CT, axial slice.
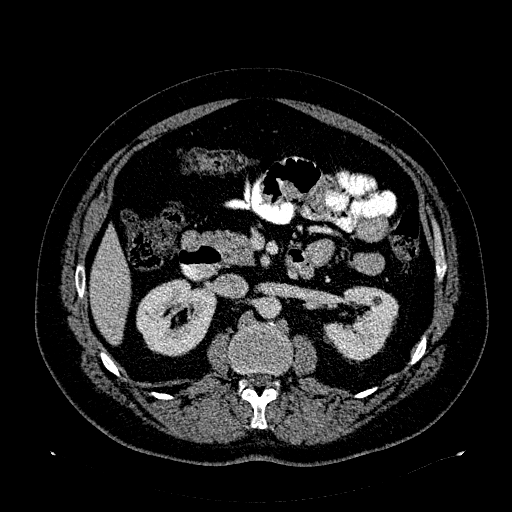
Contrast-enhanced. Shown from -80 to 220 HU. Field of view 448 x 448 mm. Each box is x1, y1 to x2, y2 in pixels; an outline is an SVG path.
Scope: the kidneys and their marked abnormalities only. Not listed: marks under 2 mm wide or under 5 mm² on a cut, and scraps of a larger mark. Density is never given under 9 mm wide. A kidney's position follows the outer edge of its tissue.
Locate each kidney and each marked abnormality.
The right renal parenchyma is at x1=135 y1=278 x2=218 y2=356. The left renal parenchyma is at x1=321 y1=284 x2=399 y2=361, at the level of its middle third.
[{"finding": "lesion", "kidney": "left", "site": "anterolateral part", "size": "9 x 9 mm", "location": "x1=371 y1=294 x2=383 y2=307"}]
No lesion is recorded in the right kidney on this cut.